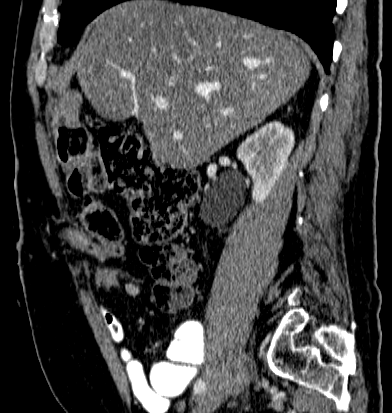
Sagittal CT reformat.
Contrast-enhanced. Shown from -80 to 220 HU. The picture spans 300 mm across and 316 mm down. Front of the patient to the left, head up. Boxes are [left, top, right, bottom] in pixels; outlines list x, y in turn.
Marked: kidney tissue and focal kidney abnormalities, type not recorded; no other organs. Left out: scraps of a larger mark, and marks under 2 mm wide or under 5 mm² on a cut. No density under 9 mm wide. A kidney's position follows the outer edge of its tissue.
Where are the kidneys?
Right kidney tissue: [235, 118, 295, 204].
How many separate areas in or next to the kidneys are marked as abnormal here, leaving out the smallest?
None to list on this cut.